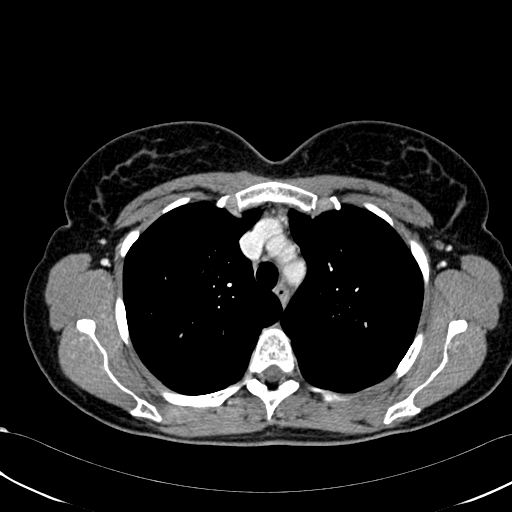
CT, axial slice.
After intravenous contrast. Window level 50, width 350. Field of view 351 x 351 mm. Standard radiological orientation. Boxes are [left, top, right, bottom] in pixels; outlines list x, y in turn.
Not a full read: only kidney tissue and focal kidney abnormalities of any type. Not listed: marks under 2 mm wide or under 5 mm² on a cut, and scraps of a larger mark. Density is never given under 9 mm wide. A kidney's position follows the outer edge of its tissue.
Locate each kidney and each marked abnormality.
No kidney is on this slice, which lies about 17 cm above the level of the kidneys.